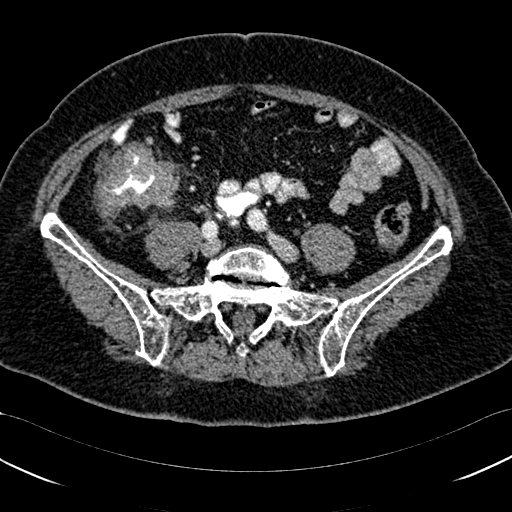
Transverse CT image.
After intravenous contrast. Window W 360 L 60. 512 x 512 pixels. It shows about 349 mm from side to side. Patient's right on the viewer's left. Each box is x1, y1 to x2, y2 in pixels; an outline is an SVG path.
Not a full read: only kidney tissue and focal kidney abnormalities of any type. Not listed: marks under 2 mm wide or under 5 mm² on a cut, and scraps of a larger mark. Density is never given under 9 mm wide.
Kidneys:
No kidney is on this slice, which lies about 5 cm below the level of the kidneys.